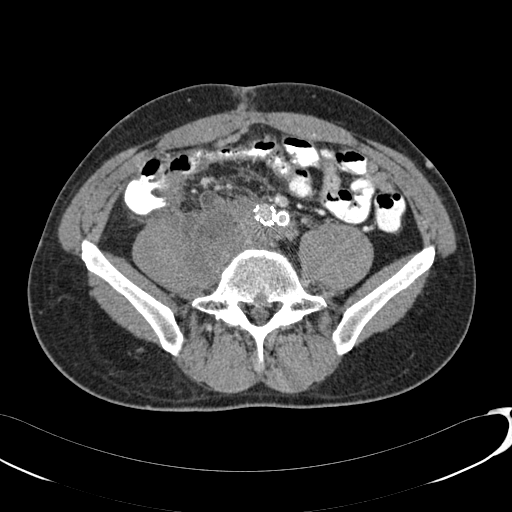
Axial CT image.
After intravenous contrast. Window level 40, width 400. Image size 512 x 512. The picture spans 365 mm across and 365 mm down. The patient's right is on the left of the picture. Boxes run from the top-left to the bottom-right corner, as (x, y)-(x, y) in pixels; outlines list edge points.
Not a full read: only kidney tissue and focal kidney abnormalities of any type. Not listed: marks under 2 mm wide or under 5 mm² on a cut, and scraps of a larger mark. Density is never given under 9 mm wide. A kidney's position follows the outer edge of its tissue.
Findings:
This slice is roughly 6 cm below the level of the kidneys and shows no kidney.